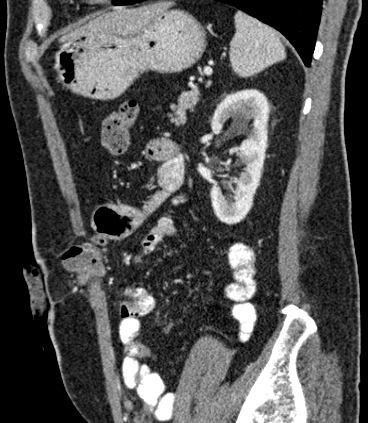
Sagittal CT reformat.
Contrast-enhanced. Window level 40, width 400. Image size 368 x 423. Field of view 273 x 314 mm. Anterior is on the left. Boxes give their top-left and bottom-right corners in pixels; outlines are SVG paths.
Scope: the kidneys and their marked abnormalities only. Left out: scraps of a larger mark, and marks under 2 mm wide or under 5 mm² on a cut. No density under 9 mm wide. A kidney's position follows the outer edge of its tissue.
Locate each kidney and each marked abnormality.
Left kidney tissue: x1=209 y1=88 x2=272 y2=227.
No focal abnormality is marked in the left kidney on this image.